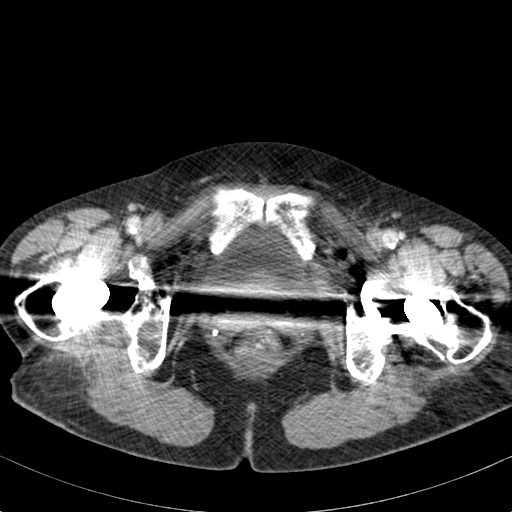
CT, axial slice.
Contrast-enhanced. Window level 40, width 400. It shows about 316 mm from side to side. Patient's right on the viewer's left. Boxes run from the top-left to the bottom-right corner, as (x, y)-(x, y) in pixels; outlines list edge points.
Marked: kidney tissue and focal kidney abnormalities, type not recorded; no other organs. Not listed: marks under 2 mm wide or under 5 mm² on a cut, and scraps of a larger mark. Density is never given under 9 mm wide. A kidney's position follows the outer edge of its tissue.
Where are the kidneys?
No kidney is on this slice, which lies roughly 19 cm below the level of the kidneys.
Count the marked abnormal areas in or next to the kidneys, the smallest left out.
None.